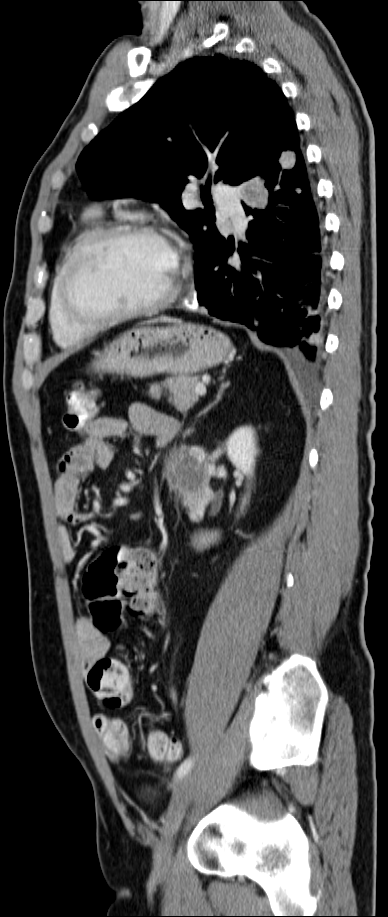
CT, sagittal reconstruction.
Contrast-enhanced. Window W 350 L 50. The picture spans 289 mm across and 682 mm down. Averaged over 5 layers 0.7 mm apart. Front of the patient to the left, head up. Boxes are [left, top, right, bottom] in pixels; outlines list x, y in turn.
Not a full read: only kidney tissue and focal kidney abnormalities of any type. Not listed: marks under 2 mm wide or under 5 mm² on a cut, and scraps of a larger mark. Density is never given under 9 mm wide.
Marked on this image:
Left kidney tissue: in three parts, outline [203, 504, 207, 504, 208, 508, 206, 510, 203, 518, 198, 521, 190, 518, 189, 513, 193, 509, 198, 508], [196, 530, 219, 550] and outline [237, 427, 255, 428, 254, 436, 257, 451, 253, 476, 250, 482, 247, 482, 244, 477, 237, 472, 227, 455, 227, 442, 235, 428].
- Focal lesion of the left kidney, anterior part, 50 by 36 mm, outline [181, 444, 198, 445, 205, 448, 205, 450, 208, 452, 207, 460, 211, 462, 209, 466, 209, 468, 212, 472, 212, 475, 209, 477, 210, 487, 212, 490, 211, 502, 194, 510, 188, 510, 182, 505, 182, 501, 174, 495, 164, 476, 165, 469, 163, 467, 171, 449]; about 60 HU inside, hypodense to the adjacent parenchyma (105 HU).